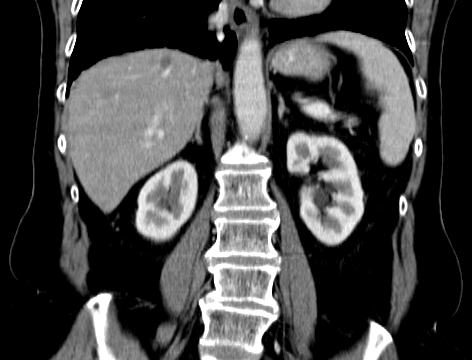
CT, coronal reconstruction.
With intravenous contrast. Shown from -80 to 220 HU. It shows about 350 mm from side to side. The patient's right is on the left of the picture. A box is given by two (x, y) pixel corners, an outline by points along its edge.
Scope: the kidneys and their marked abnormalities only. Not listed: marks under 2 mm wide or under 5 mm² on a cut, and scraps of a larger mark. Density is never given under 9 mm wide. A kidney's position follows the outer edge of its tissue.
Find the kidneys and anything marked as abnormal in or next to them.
Right kidney tissue: outline (180, 156) (191, 160) (198, 177) (196, 206) (191, 216) (174, 236) (163, 242) (154, 242) (143, 236) (138, 231) (136, 226) (136, 214) (138, 209) (139, 195) (148, 178) (152, 174). Left kidney tissue: outline (298, 131) (308, 134) (327, 135) (337, 138) (349, 150) (357, 166) (359, 180) (361, 182) (362, 189) (364, 192) (364, 213) (354, 228) (354, 230) (345, 241) (335, 246) (328, 246) (320, 242) (307, 227) (300, 214) (300, 192) (303, 187) (310, 185) (316, 186) (316, 190) (313, 195) (313, 200) (319, 207) (320, 212) (322, 214) (324, 214) (326, 212) (327, 207) (331, 207) (334, 205) (337, 193) (328, 182) (325, 182) (324, 179) (320, 177) (320, 173) (326, 169) (326, 166) (322, 159) (313, 162) (309, 166) (309, 171) (307, 174) (292, 174) (289, 172) (287, 167) (287, 144) (292, 134).
[{"finding": "focal abnormality", "kidney": "right", "notes": "seen only at its margin on this cut", "location": "(154, 198)-(171, 212)"},
{"finding": "focal abnormality", "kidney": "left", "site": "medial middle third", "size": "13 by 13 mm", "density": "about 10 HU inside, close to water in density", "location": "(312, 188)-(330, 207)"}]